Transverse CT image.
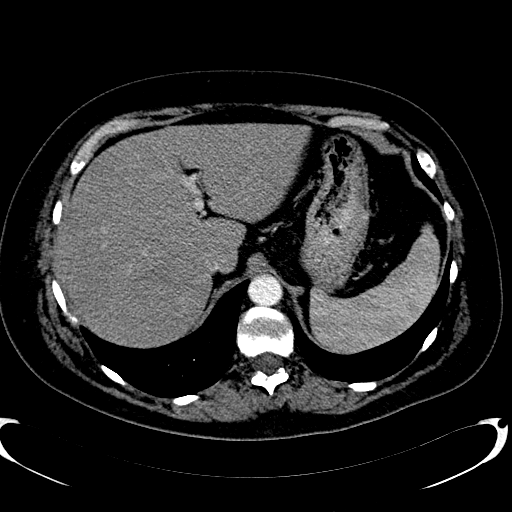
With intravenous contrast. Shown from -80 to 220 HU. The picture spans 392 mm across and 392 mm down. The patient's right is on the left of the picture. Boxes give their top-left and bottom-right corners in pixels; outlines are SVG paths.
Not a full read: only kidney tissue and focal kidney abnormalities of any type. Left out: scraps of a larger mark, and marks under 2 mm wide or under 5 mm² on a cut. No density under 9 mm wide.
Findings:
This slice is about 4 cm above the level of the kidneys and shows no kidney.